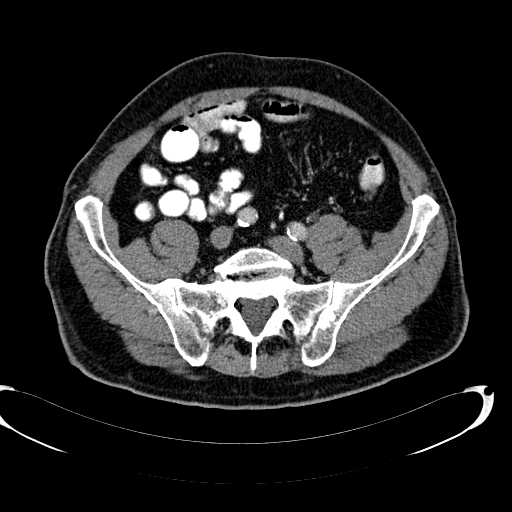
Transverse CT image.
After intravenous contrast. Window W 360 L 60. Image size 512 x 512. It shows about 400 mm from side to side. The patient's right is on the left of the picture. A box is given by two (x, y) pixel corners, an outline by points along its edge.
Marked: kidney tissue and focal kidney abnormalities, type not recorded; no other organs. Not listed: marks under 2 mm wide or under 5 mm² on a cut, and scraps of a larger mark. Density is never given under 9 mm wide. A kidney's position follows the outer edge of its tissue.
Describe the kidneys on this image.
No kidney is on this slice, which lies roughly 7 cm below the level of the kidney.